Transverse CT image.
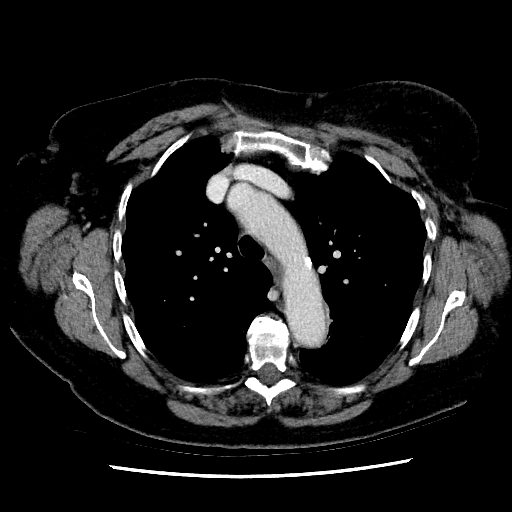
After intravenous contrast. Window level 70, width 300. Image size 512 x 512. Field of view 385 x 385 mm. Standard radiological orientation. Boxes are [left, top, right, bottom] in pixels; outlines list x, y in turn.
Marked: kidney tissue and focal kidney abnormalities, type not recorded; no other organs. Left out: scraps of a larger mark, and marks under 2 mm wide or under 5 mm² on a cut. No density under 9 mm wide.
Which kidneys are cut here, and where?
No kidney is on this slice, which lies roughly 13 cm above the level of the kidneys.
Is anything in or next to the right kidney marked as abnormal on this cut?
No.
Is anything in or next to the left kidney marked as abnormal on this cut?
No.